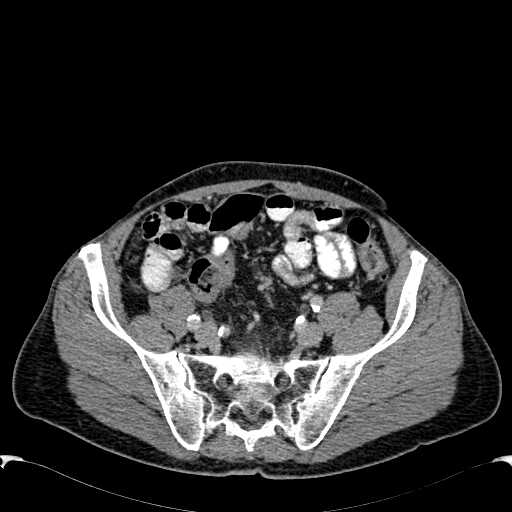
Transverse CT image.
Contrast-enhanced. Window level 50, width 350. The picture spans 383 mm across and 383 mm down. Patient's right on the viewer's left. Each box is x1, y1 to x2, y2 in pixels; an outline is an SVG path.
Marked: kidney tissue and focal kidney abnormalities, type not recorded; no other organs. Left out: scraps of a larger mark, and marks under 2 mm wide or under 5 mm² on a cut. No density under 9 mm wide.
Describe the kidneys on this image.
The slice lies below the level of the kidneys, by about 9 cm; no kidney tissue is cut.